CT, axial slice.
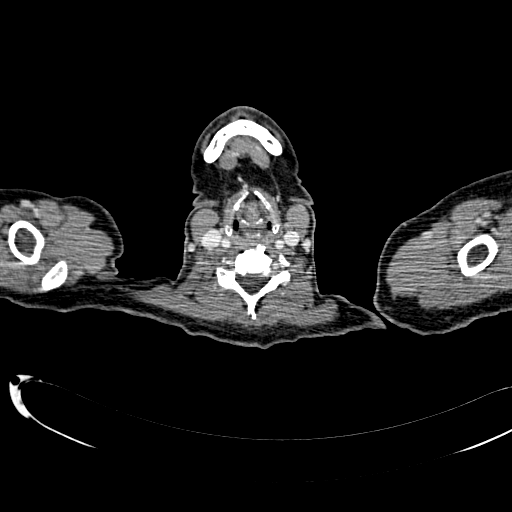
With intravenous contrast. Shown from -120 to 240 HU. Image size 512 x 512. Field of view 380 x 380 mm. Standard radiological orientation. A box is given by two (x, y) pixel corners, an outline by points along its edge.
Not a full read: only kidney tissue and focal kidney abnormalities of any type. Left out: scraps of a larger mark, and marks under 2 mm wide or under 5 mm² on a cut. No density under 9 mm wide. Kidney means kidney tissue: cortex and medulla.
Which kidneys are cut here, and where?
The slice lies above the level of the kidneys, by about 28 cm; no kidney tissue is cut.
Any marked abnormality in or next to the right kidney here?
No.
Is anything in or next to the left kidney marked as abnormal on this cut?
No.